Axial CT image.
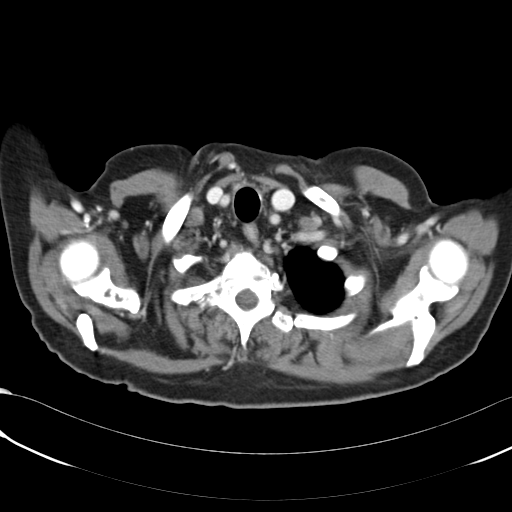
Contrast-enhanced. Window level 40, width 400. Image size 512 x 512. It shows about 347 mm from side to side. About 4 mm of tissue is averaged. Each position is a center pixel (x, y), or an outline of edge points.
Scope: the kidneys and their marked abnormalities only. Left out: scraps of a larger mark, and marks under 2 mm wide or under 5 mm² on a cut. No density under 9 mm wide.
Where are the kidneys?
No kidney is on this slice, which lies about 22 cm above the level of the kidneys.
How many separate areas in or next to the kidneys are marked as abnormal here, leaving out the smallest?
None.